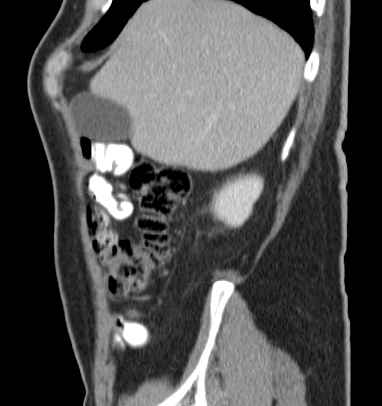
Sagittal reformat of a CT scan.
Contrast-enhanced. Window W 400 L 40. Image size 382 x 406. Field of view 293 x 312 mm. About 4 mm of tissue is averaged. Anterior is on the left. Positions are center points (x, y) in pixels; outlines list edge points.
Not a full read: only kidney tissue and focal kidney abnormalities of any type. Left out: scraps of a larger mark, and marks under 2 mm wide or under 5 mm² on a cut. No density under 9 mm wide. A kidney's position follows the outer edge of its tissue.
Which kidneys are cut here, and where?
Right kidney tissue: outline (243, 176) (257, 176) (263, 182) (263, 187) (247, 219) (242, 224) (236, 227) (231, 227) (226, 225) (213, 213) (212, 205) (216, 194) (219, 193) (220, 190) (226, 184) (233, 181) (236, 178) (241, 178).
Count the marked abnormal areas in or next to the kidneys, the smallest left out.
None.
No focal abnormality is marked in the right kidney on this image.